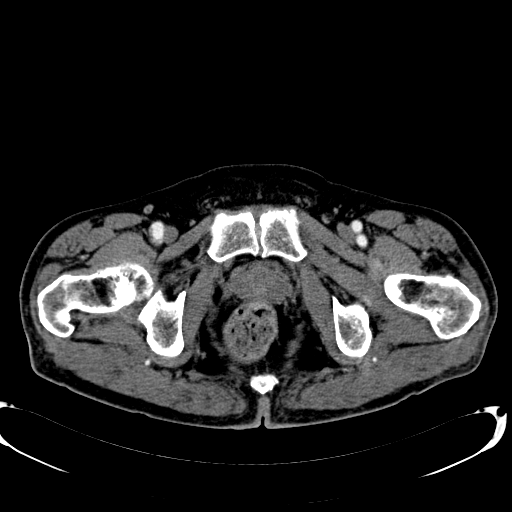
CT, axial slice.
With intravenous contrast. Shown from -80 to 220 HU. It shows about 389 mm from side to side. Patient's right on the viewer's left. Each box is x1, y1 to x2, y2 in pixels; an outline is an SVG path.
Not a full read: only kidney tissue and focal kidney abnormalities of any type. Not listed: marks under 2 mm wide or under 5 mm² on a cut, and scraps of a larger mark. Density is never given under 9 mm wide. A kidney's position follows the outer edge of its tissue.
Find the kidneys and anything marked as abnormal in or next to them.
No kidney is on this slice, which lies about 19 cm below the level of the kidney.